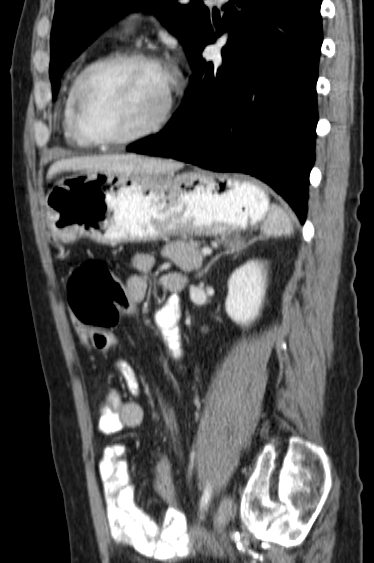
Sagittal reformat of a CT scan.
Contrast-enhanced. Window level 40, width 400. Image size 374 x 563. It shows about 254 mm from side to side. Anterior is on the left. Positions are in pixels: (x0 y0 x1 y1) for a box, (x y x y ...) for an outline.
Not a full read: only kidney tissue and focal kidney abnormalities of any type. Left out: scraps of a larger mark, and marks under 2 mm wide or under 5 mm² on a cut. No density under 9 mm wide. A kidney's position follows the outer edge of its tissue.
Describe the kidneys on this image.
The left renal parenchyma is at (224 259 269 328).
The left kidney shows no marked abnormality here.